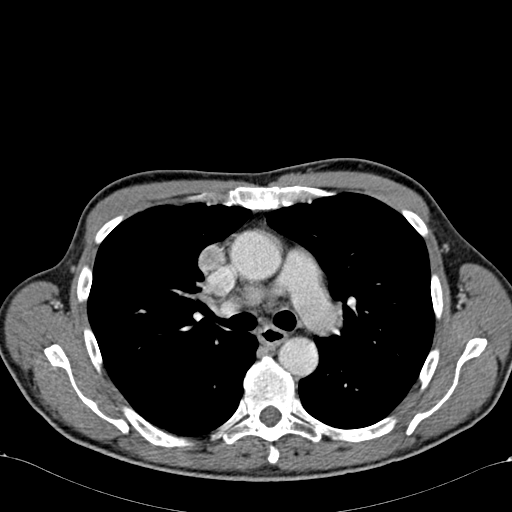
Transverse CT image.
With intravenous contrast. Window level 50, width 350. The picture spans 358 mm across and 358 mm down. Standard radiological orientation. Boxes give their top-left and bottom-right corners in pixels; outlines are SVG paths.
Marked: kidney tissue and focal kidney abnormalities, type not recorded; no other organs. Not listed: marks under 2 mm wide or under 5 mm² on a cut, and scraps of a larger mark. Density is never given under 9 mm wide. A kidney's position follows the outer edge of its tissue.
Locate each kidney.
The slice lies above the level of the kidney, by roughly 17 cm; no kidney tissue is cut.
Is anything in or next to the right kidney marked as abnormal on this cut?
No.
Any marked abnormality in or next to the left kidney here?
No.